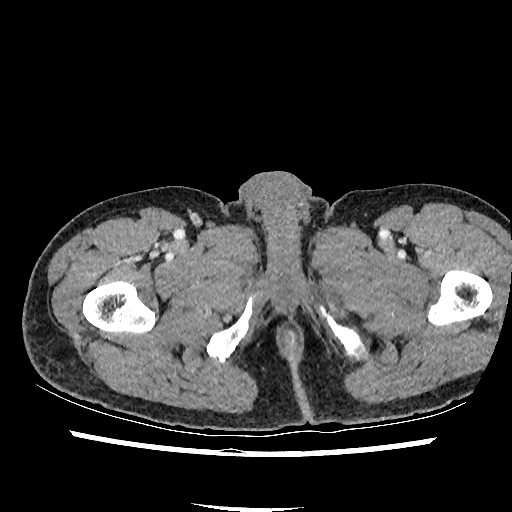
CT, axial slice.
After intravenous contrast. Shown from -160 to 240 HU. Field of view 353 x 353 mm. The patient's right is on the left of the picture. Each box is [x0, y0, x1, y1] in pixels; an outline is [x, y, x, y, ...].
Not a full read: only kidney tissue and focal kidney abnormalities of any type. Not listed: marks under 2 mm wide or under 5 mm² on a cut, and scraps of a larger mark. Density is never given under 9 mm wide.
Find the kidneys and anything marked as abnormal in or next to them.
The slice lies below the level of the kidneys, by about 24 cm; no kidney tissue is cut.